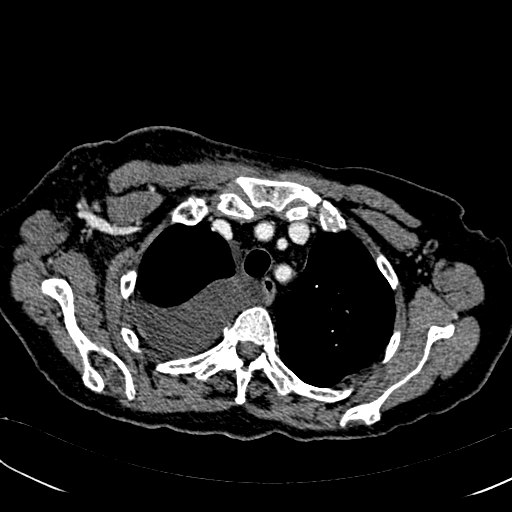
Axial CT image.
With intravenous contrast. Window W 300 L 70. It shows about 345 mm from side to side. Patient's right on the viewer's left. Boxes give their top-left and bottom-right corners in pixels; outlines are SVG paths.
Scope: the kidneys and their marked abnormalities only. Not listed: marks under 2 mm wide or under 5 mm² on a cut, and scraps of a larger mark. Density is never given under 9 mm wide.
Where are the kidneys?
The slice lies above the level of the kidney, by about 21 cm; no kidney tissue is cut.
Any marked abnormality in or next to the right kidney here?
No.
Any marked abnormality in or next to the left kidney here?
No.